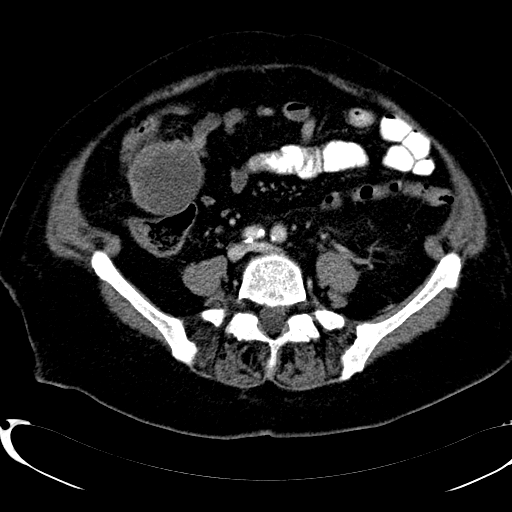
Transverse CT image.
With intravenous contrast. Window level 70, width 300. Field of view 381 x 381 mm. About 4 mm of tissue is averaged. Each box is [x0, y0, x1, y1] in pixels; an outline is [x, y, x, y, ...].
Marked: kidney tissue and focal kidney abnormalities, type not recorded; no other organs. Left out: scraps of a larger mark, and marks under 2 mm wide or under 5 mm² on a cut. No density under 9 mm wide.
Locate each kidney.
The slice lies below the level of the kidneys, by less than 3 cm; no kidney tissue is cut.
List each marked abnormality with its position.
None.